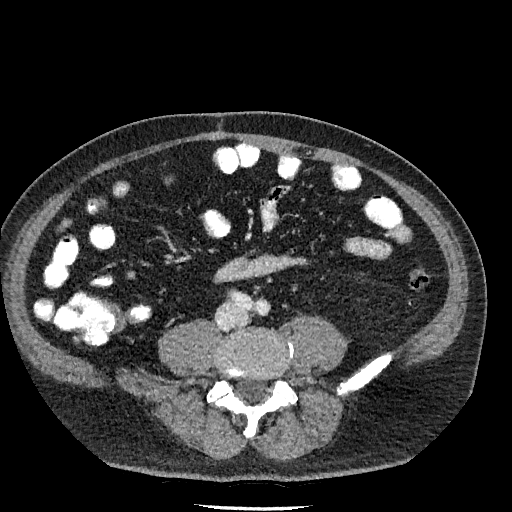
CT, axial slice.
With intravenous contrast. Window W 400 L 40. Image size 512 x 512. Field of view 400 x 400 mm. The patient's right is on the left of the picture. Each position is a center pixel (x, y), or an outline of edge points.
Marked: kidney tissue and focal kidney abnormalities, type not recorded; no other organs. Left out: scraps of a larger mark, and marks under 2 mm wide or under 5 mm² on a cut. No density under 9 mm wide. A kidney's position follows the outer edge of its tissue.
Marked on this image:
No kidney is on this slice, which lies less than 3 cm below the level of the kidney.